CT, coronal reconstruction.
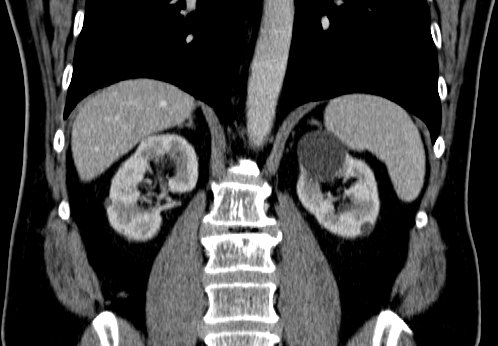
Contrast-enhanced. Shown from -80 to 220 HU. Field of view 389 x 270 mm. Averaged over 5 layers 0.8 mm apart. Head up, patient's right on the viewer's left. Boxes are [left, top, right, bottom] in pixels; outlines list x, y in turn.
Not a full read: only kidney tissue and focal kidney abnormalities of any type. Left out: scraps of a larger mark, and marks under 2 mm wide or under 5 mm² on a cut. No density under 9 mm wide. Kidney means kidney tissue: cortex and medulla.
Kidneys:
Right kidney [104, 134, 200, 242]. Left kidney tissue: outline [346, 151, 370, 168, 376, 180, 378, 196, 380, 201, 380, 210, 376, 222, 373, 224, 370, 221, 365, 221, 360, 227, 360, 235, 351, 239, 337, 236, 327, 231, 300, 201, 297, 190, 300, 169, 303, 168, 304, 173, 311, 179, 324, 182, 322, 186, 322, 191, 325, 195, 327, 194, 331, 198, 337, 210, 339, 210, 346, 206, 349, 202, 349, 199, 346, 195, 346, 191, 350, 186, 353, 185, 354, 180, 349, 178, 336, 178, 336, 174, 346, 163].
Focal lesion of the right kidney, lateral part, 0.7 x 0.6 cm, at [103, 199, 113, 208].
Focal lesion of the left kidney, medial upper third, 4.3 x 3.7 cm, outline [316, 129, 332, 131, 333, 134, 341, 142, 347, 154, 347, 161, 345, 166, 337, 174, 335, 180, 331, 182, 322, 182, 310, 179, 304, 174, 304, 170, 298, 160, 297, 146, 302, 136]; attenuation near 5 HU, close to water in density, hypodense to the adjacent parenchyma (75 HU).
The left kidney has a focal lesion of 1.3 x 1.1 cm, lateral part, at [359, 220, 375, 236]; attenuation near 15 HU, lower than the kidney tissue beside it (about 120 HU).